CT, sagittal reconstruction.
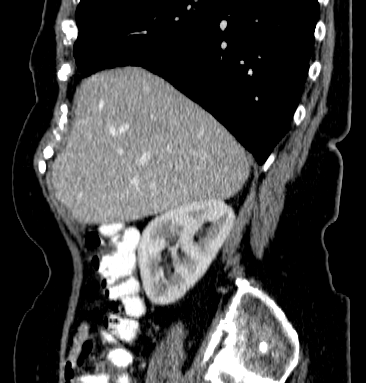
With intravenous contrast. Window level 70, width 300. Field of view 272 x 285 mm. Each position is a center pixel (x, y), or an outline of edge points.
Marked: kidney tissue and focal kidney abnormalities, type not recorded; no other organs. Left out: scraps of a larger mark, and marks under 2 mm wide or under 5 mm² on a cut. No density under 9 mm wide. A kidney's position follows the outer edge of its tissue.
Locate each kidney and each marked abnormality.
Right kidney tissue: outline (214, 200) (220, 200) (226, 206) (230, 206) (234, 212) (235, 219) (233, 221) (232, 227) (201, 278) (191, 287) (184, 296) (172, 302) (169, 306) (158, 306) (149, 298) (143, 286) (138, 250) (141, 243) (142, 232) (144, 228) (158, 216) (161, 216) (171, 210) (180, 208) (190, 202) (211, 202).
The right kidney shows no marked abnormality here.